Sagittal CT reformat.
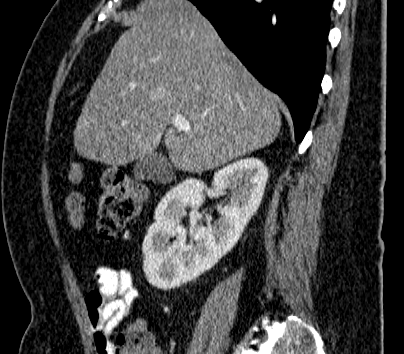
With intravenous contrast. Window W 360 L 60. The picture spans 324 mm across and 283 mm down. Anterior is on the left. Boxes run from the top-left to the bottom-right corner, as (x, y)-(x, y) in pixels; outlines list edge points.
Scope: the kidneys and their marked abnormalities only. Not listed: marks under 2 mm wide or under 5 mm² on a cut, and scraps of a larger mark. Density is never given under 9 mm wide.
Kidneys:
Right kidney (140, 155)-(270, 293).
No lesion is recorded in the right kidney on this cut.